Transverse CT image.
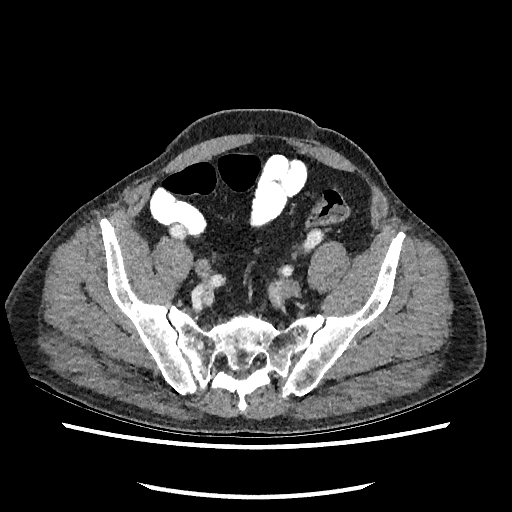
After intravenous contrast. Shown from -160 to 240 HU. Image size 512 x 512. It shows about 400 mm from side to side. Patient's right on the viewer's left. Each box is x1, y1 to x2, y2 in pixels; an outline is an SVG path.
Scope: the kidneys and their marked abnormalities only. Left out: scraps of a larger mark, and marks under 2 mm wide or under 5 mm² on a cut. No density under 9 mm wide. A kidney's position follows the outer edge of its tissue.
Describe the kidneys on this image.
The slice lies below the level of the kidneys, by about 10 cm; no kidney tissue is cut.